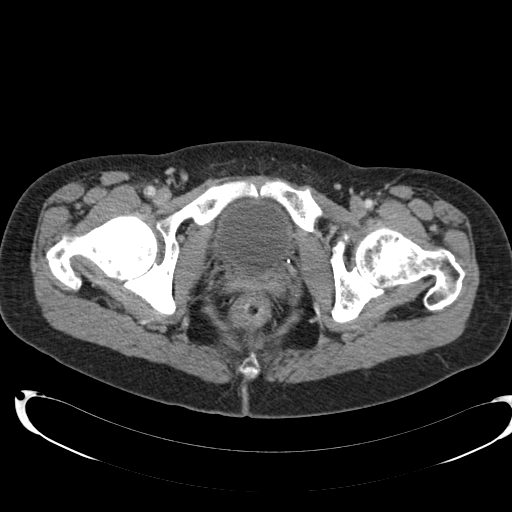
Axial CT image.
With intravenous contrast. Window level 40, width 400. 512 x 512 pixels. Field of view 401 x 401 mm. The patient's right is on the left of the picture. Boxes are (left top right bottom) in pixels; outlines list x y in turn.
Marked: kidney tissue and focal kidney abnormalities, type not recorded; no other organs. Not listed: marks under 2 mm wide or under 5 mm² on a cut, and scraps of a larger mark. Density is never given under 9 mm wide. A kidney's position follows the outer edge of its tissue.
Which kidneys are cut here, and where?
This slice is roughly 15 cm below the level of the kidneys and shows no kidney.
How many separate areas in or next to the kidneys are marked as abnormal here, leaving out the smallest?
None.